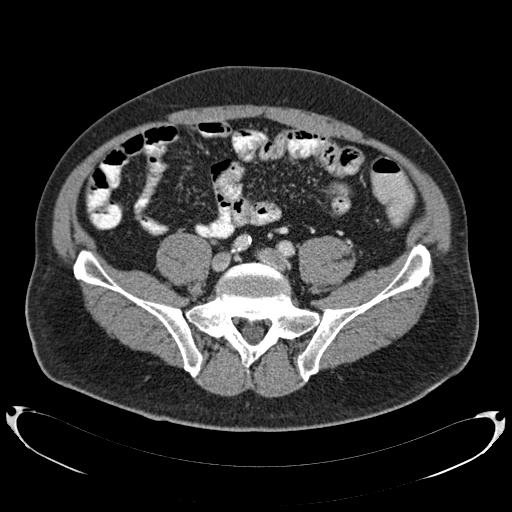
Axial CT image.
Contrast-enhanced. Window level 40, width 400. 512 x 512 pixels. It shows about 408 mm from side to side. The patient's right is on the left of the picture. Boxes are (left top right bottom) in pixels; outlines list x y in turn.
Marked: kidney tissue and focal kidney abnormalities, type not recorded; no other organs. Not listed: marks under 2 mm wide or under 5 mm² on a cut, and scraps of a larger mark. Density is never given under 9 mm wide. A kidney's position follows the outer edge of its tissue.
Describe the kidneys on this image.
No kidney is on this slice, which lies about 3 cm below the level of the kidneys.